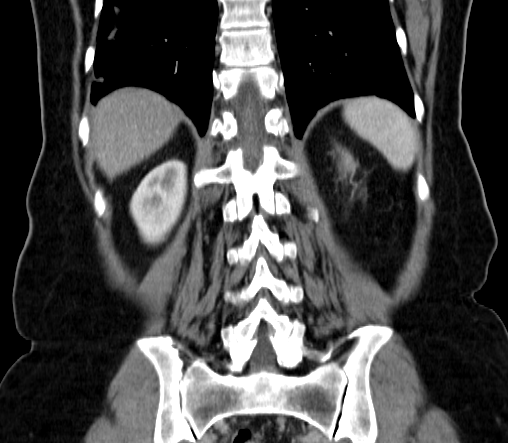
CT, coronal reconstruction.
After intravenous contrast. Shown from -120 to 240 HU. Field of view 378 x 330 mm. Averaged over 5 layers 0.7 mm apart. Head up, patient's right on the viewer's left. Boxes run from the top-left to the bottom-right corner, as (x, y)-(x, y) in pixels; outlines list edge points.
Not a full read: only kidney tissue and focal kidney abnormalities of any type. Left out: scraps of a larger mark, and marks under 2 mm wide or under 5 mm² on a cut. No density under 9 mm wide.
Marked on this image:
Right kidney tissue: outline (170, 159) (179, 159) (184, 163) (185, 168) (187, 170) (185, 198) (179, 217) (172, 228) (161, 240) (158, 242) (152, 242) (141, 234) (130, 211) (130, 203) (133, 194) (144, 178) (156, 166). Left kidney tissue: outline (342, 151) (349, 154) (353, 158) (353, 160) (356, 164) (355, 172) (352, 176) (344, 173) (344, 171) (341, 167) (341, 152).
No focal abnormality is marked in either kidney on this image.